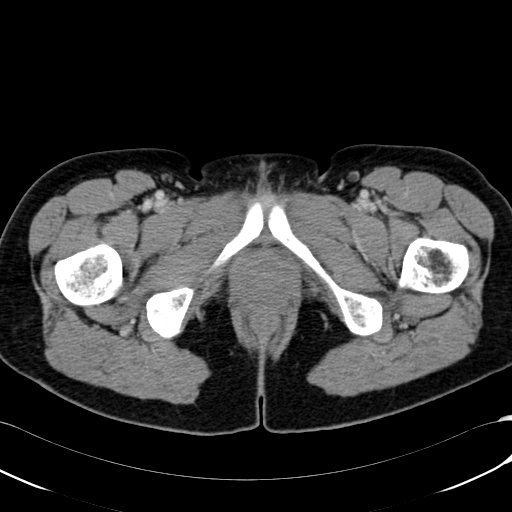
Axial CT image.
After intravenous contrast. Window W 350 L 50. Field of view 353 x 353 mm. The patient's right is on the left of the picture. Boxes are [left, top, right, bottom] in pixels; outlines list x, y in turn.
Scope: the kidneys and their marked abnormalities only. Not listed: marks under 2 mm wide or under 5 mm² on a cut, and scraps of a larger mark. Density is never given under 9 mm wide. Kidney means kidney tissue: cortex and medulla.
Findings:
This slice is about 21 cm below the level of the kidneys and shows no kidney.